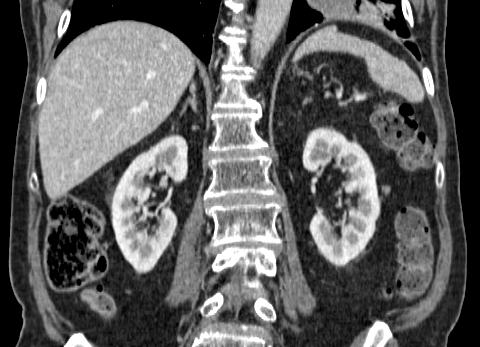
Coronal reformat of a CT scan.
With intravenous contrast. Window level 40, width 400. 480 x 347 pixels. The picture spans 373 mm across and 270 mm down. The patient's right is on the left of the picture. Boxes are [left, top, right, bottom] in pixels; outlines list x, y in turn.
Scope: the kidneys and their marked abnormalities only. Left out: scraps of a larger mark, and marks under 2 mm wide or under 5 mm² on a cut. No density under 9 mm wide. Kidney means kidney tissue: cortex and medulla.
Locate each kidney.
Right kidney tissue: [109, 133, 190, 276]. Left kidney [301, 125, 383, 268].
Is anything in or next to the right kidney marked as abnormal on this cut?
No. No focal abnormality is marked in the right kidney on this image.
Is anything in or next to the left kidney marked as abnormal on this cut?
No. No focal lesion is recorded in the left kidney on this cut.